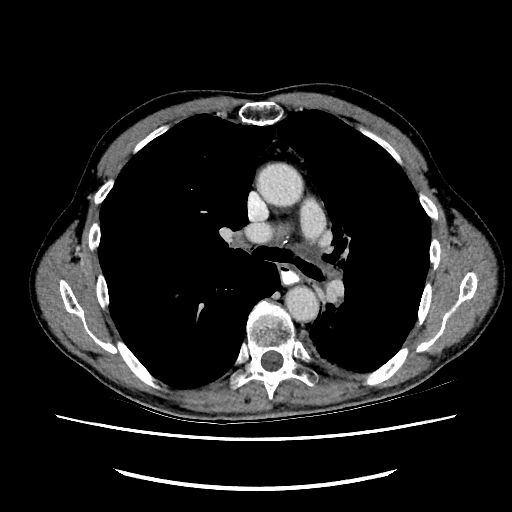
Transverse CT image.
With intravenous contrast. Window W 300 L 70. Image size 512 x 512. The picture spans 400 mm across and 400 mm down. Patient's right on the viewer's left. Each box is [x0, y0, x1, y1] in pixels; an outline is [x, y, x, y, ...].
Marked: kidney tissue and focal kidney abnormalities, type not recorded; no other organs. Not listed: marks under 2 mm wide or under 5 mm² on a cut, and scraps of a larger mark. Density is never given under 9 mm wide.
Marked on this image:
This slice is roughly 15 cm above the level of the kidneys and shows no kidney.